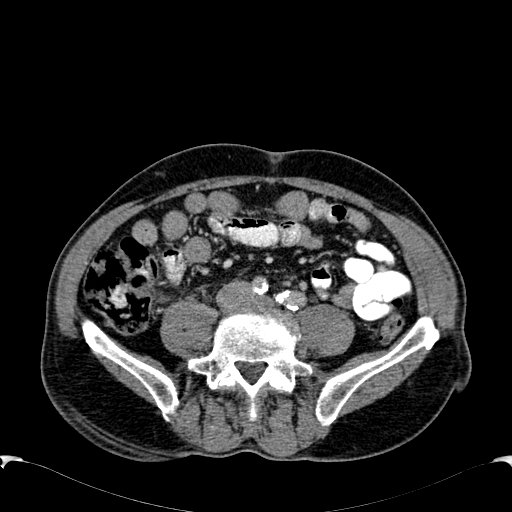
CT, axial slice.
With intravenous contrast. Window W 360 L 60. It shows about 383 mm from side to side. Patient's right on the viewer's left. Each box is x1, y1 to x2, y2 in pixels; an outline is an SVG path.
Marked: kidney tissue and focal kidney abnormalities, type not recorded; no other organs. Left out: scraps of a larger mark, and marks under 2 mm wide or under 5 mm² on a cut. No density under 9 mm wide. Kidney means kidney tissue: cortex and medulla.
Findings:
This slice is roughly 4 cm below the level of the kidneys and shows no kidney.